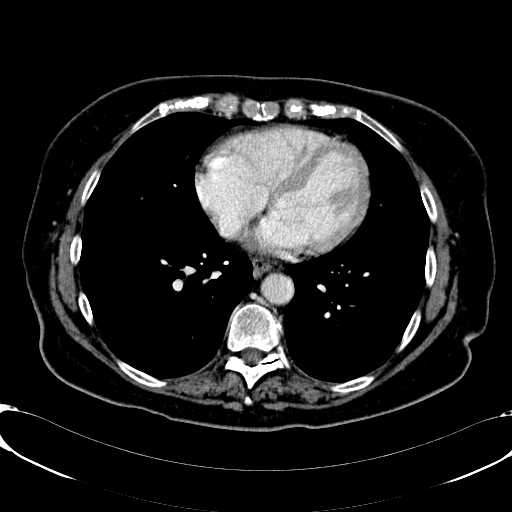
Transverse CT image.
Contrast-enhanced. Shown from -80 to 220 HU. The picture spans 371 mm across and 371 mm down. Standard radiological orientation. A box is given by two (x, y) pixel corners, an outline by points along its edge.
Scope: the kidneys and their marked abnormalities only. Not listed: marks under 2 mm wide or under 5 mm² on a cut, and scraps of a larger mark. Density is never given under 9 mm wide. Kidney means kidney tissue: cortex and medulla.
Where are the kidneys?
This slice is about 7 cm above the level of the kidneys and shows no kidney.
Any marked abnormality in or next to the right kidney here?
No.
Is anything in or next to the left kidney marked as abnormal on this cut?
No.